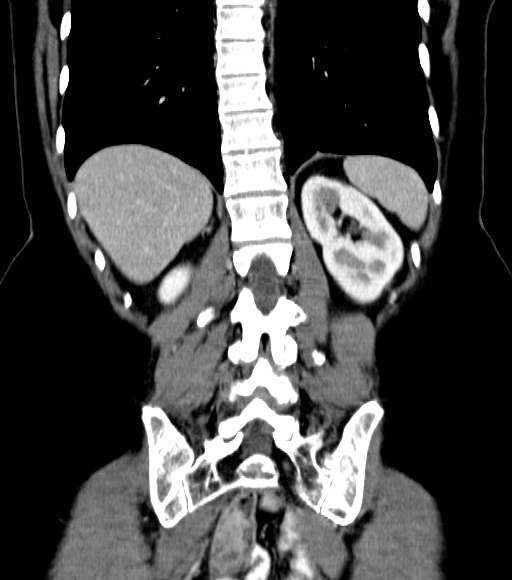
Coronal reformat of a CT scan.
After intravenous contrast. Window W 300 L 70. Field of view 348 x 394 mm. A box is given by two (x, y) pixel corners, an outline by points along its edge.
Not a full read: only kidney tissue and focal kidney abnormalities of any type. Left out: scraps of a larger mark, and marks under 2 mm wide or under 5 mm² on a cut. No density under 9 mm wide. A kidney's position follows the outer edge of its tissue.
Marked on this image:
The right renal parenchyma is at (156, 265)-(193, 304). Left kidney (299, 173)-(406, 304).
No focal lesion is recorded in either kidney on this cut.